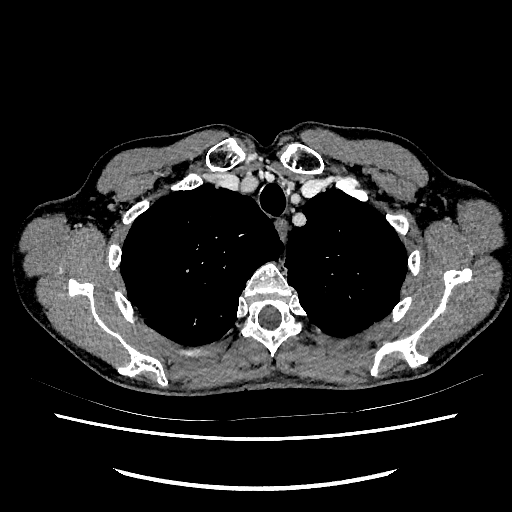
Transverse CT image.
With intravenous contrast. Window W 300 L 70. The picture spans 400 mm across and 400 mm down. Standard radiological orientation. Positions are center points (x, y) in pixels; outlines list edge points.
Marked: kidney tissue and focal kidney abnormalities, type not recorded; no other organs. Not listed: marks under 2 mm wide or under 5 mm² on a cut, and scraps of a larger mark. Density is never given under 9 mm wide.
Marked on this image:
No kidney is on this slice, which lies about 23 cm above the level of the kidneys.